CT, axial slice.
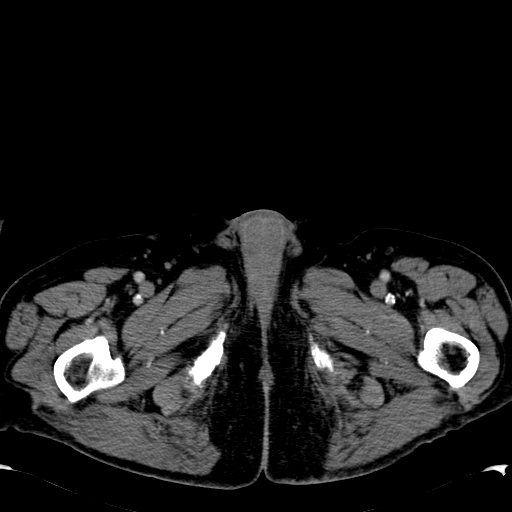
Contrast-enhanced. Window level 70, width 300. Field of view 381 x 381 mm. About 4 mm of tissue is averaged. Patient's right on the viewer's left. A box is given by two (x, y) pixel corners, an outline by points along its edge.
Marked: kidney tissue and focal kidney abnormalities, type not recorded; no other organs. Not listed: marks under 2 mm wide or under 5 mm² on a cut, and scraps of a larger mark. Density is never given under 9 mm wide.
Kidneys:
The slice lies below the level of the kidneys, by about 26 cm; no kidney tissue is cut.